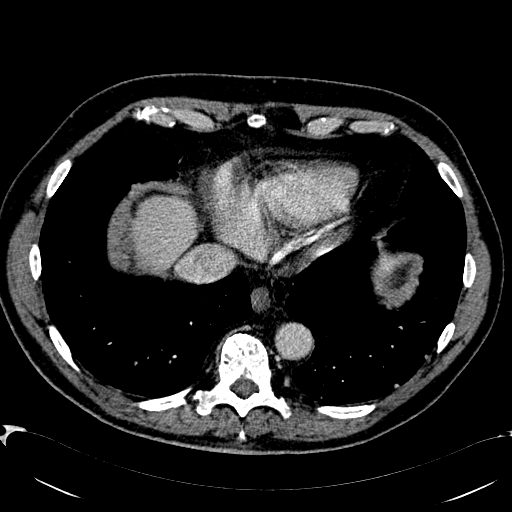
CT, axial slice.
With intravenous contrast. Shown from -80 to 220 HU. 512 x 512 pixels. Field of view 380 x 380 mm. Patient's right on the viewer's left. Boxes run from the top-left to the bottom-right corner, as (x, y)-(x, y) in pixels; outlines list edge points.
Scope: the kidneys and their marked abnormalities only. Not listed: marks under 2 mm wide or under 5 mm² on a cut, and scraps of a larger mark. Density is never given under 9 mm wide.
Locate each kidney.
This slice is about 6 cm above the level of the kidney and shows no kidney.
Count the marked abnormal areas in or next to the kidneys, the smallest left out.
None.